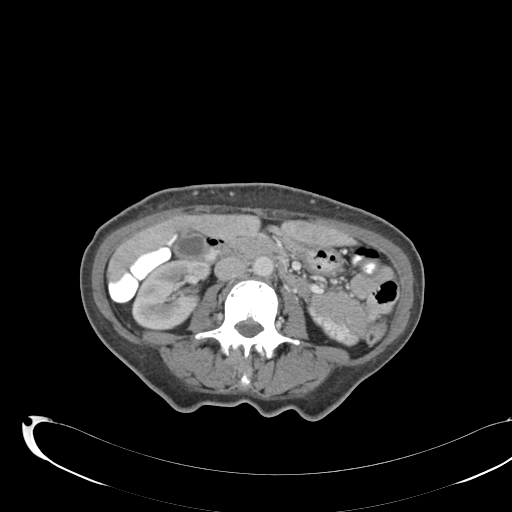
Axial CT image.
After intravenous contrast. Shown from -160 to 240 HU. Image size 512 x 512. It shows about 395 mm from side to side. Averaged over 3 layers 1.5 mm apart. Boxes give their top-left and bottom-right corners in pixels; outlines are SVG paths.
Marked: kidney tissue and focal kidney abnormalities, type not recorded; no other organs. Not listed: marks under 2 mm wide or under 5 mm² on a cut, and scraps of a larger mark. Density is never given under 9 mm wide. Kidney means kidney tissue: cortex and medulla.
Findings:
Right kidney tissue: outline M172 261H203L209 264V275L207 277L204 279H194L190 282H187L183 285L176 287L164 299L166 301L169 302L178 297L197 296L199 301L189 316L174 327L167 329L146 327L138 323L133 315V309L141 285L150 275L161 266Z, cut through its mid portion. The left kidney is not seen on this cut.
No lesion is recorded in the right kidney on this cut.